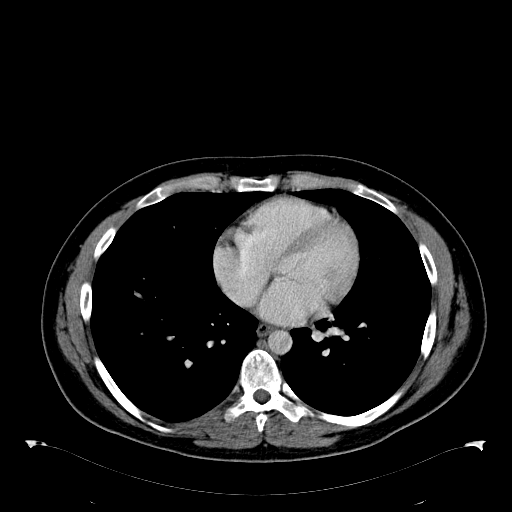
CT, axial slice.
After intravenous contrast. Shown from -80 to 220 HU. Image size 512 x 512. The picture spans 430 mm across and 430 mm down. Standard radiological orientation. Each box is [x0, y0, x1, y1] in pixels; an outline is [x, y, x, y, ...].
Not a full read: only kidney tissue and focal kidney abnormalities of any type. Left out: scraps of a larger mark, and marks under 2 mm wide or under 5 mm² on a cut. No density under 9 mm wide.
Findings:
No kidney is on this slice, which lies roughly 11 cm above the level of the kidneys.